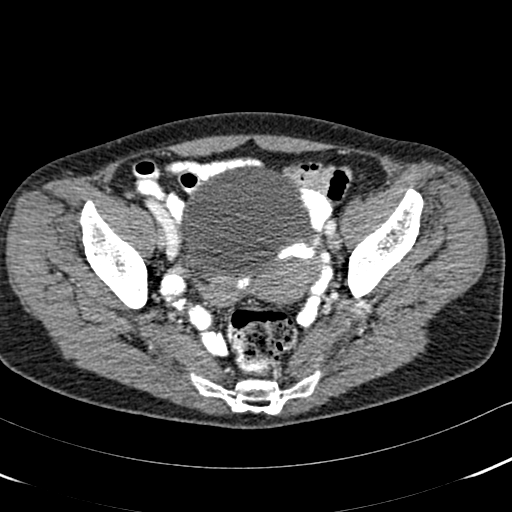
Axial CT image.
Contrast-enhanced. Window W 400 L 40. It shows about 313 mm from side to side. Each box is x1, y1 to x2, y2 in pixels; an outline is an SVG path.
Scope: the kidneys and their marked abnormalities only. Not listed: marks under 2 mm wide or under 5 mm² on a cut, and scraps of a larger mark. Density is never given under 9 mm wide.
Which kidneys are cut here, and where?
The slice lies below the level of the kidneys, by about 13 cm; no kidney tissue is cut.
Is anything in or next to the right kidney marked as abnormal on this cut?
No.
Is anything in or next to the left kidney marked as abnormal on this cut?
No.